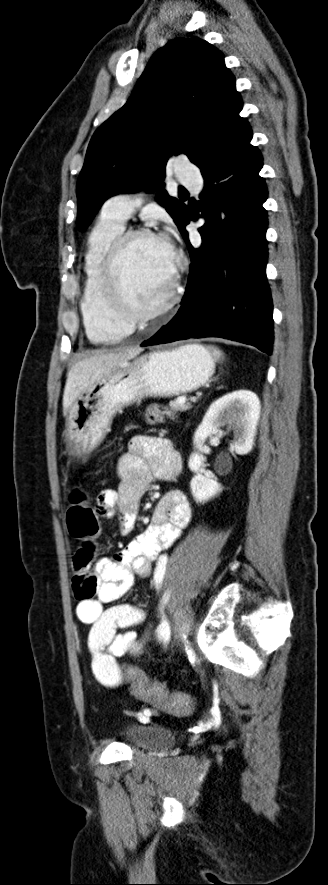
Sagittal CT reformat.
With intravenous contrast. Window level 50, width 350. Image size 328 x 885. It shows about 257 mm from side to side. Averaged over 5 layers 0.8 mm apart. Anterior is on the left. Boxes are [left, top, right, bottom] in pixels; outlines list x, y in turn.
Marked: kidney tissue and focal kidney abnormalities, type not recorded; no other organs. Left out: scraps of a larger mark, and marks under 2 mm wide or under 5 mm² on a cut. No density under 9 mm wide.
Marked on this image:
Left kidney tissue: in two parts, outline [194, 452, 204, 457, 204, 462, 200, 466, 200, 471, 208, 479, 214, 480, 219, 485, 218, 491, 215, 495, 207, 501, 198, 501, 194, 496, 191, 489, 191, 481, 194, 478, 195, 474, 189, 466, 189, 460] and outline [238, 390, 248, 390, 254, 393, 259, 399, 258, 420, 256, 423, 256, 431, 251, 449, 245, 454, 238, 454, 235, 451, 234, 445, 236, 442, 236, 435, 234, 433, 234, 430, 231, 428, 226, 428, 224, 430, 225, 432, 212, 435, 206, 439, 202, 445, 195, 445, 195, 434, 211, 406, 218, 399].
No focal abnormality is marked in the left kidney on this image.